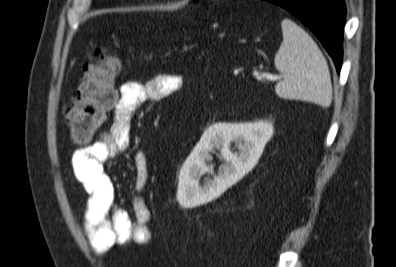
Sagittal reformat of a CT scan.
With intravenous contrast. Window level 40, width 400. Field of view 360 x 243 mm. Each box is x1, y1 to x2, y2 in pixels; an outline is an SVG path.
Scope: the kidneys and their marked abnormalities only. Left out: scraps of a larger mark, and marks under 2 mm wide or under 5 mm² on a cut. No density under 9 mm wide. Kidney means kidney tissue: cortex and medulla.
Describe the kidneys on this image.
Left kidney tissue: outline M254 121L268 122L273 127V135L263 148L259 161L256 165L243 178L224 191L218 198L213 201L192 209H187L180 206L176 197L178 177L183 162L190 155L193 147L208 128L217 122L250 123Z.
The left kidney shows no marked focal lesion here.